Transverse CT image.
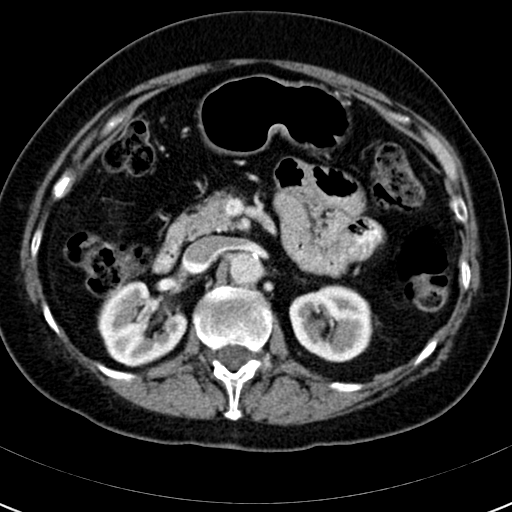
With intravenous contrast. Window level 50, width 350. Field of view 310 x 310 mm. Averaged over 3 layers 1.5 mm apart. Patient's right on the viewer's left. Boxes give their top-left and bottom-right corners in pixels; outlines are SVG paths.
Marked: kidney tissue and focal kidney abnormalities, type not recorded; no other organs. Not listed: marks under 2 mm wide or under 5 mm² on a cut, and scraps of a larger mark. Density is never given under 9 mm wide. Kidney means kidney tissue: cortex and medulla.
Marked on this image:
The right renal parenchyma is at x1=98 y1=280 x2=189 y2=368. The left renal parenchyma is at x1=287 y1=284 x2=372 y2=364.
No focal lesion is recorded in either kidney on this cut.